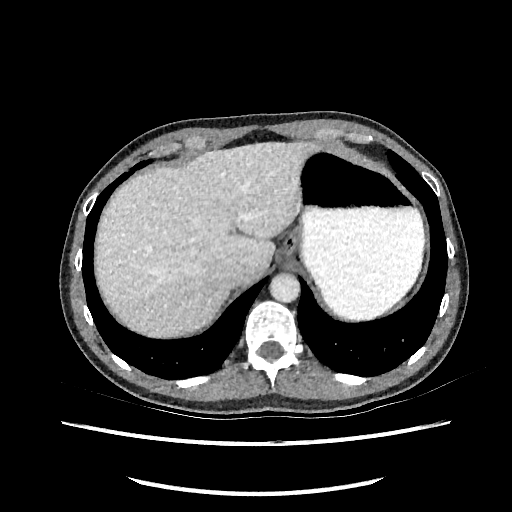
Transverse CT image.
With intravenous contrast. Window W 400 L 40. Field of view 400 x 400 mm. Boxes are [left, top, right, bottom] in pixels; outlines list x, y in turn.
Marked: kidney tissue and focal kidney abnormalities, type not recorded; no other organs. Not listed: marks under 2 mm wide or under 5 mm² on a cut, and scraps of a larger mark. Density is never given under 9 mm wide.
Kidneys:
The slice lies above the level of the kidneys, by about 3 cm; no kidney tissue is cut.